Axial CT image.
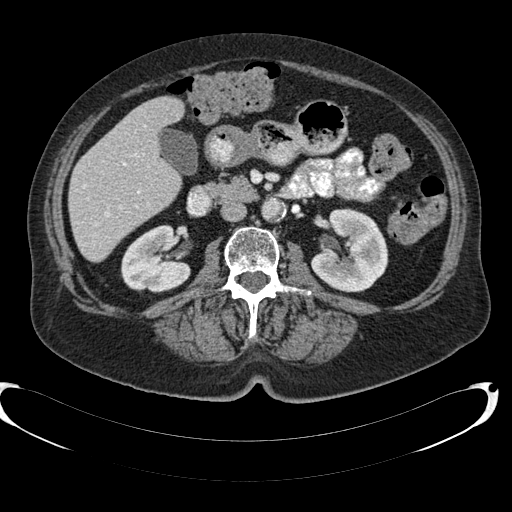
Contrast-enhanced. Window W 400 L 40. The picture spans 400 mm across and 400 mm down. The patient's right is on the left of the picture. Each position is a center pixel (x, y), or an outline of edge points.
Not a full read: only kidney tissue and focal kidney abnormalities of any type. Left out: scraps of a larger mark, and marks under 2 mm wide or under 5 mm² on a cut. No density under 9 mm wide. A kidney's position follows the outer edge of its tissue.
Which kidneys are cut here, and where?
Right kidney tissue: outline (161, 225) (168, 225) (173, 229) (173, 241) (170, 247) (163, 249) (156, 254) (160, 256) (160, 259) (164, 262) (184, 262) (189, 266) (189, 276) (178, 287) (166, 289) (165, 291) (161, 292) (152, 292) (147, 288) (133, 289) (124, 282) (122, 274) (122, 262) (125, 252) (136, 239) (142, 236) (143, 234) (149, 232) (150, 230) (160, 227), cut through its middle third. Left kidney tissue: outline (334, 210) (353, 210) (369, 216) (378, 225) (380, 232) (383, 234) (385, 243) (387, 244) (387, 268) (385, 269) (383, 275) (377, 279) (371, 287) (365, 289) (364, 291) (349, 292) (334, 288) (332, 285) (324, 282) (312, 269) (312, 259) (319, 253) (330, 254) (341, 261) (352, 260) (351, 240) (347, 237) (340, 236) (335, 232) (332, 224) (330, 223) (330, 214), at the level of its middle third.
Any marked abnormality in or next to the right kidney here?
No. No abnormality is recorded in the right kidney on this cut.
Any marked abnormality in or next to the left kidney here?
None to list on this cut.